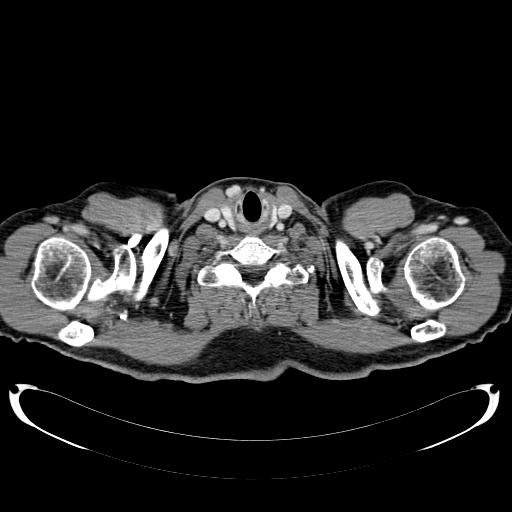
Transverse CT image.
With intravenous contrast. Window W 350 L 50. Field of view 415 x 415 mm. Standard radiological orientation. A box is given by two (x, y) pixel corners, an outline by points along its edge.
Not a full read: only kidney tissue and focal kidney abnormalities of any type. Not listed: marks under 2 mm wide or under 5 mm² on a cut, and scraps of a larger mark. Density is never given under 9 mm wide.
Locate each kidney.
This slice is about 26 cm above the level of the kidneys and shows no kidney.
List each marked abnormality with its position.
None.